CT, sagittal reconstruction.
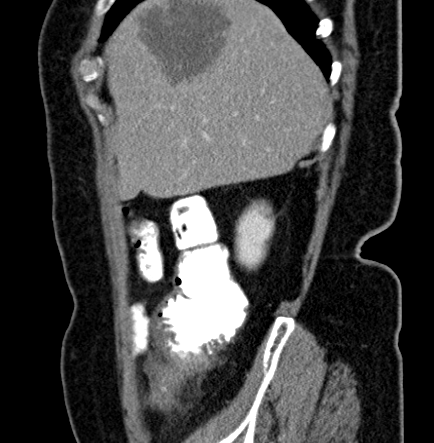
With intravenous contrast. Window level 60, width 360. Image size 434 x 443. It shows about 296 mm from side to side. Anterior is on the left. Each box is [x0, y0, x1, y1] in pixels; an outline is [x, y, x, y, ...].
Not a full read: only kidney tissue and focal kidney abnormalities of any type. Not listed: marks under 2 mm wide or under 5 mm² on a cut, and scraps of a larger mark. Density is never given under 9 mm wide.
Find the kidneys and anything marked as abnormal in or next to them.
Right kidney tissue: outline [257, 202, 266, 203, 269, 206, 270, 217, 273, 226, 270, 237, 265, 242, 264, 252, 260, 261, 254, 266, 246, 266, 238, 258, 238, 248, 236, 244, 238, 237, 238, 223, 242, 215, 253, 204].
The right kidney shows no marked lesion here.